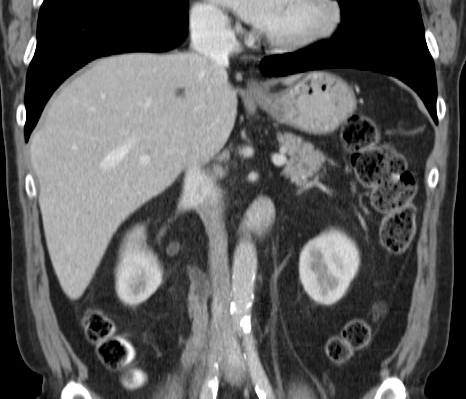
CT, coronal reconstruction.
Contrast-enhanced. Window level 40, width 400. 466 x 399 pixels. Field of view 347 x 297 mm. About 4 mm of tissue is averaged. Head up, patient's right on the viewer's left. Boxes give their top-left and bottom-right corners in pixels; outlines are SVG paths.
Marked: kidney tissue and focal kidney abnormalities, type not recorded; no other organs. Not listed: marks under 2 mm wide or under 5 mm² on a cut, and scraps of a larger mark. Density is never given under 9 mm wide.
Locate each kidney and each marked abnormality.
Right kidney tissue: outline M137 227H141L143 230L142 246L147 251H149L159 263L161 268V283L156 291L143 304L139 306H127L123 304L119 299L116 290L117 269L121 258V253L125 247L128 236L130 232Z. Left kidney tissue: outline M325 231H340L347 235L357 247L360 261L356 276L350 284L349 289L341 300L335 304H317L307 294L299 275V259L302 249L308 241L312 240Z.
No abnormality is recorded in either kidney on this cut.